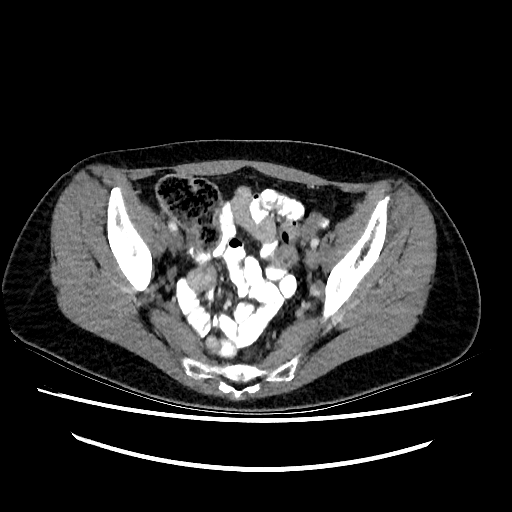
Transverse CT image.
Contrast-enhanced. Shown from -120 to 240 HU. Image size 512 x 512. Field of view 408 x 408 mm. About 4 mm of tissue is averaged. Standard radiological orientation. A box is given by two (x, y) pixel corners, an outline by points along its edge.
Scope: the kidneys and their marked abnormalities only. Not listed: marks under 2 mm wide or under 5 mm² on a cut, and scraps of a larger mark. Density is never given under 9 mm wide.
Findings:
No kidney is on this slice, which lies roughly 13 cm below the level of the kidneys.